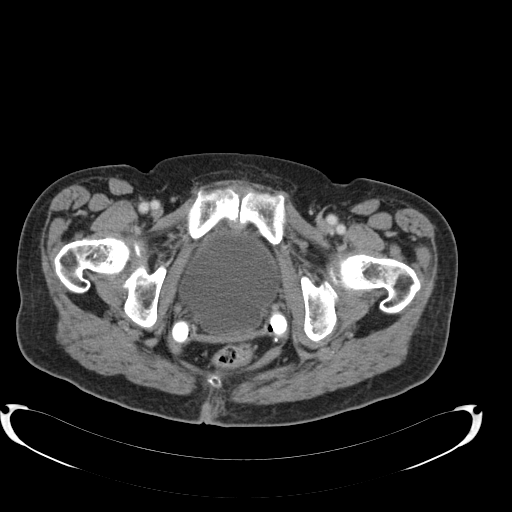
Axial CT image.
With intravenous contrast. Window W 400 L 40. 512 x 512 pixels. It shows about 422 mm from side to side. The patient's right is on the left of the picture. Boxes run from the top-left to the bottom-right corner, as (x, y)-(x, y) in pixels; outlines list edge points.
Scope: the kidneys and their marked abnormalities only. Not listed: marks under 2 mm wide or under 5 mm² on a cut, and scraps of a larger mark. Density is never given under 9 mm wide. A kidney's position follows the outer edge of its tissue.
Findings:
The slice lies below the level of the kidneys, by about 20 cm; no kidney tissue is cut.